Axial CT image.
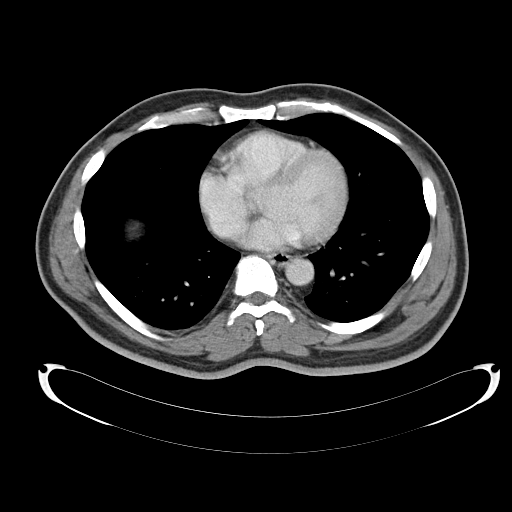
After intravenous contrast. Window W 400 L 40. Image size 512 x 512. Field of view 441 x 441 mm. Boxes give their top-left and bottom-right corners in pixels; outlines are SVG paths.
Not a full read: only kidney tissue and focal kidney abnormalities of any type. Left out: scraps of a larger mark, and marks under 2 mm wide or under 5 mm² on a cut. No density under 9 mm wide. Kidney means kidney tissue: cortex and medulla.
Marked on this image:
The slice lies above the level of the kidneys, by about 9 cm; no kidney tissue is cut.